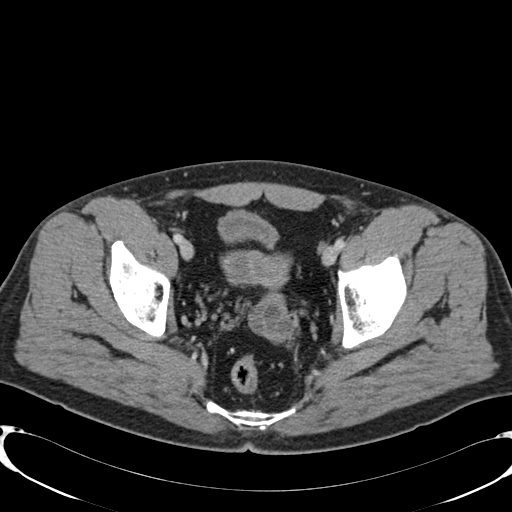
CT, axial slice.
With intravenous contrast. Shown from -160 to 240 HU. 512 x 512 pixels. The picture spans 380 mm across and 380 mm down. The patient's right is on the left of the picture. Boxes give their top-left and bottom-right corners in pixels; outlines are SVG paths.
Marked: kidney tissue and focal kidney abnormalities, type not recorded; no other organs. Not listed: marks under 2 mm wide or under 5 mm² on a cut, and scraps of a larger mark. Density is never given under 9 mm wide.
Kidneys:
No kidney is on this slice, which lies roughly 19 cm below the level of the kidneys.